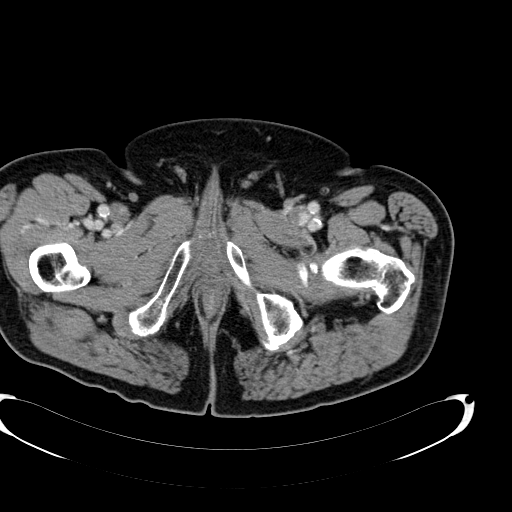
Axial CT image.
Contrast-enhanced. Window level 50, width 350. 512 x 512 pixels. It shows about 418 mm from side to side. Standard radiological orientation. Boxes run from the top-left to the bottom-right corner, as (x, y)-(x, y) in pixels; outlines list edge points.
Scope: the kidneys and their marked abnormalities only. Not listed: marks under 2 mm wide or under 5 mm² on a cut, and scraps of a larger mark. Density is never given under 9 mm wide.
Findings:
No kidney is on this slice, which lies roughly 19 cm below the level of the kidneys.